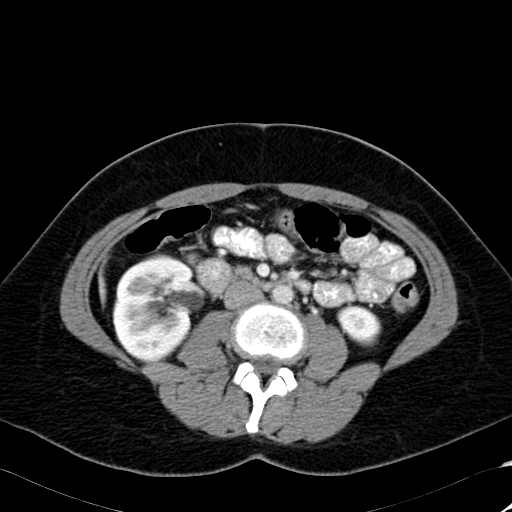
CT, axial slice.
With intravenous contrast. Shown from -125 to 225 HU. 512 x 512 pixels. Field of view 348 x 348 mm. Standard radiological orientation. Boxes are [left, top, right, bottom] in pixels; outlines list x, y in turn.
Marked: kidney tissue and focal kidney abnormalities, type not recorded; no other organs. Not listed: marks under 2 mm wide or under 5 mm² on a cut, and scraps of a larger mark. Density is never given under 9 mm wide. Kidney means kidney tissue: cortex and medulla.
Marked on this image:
Right kidney tissue: [111, 256, 194, 362]; the slice crosses its interpolar region. The left renal parenchyma is at [337, 305, 381, 345], at the level of its lower pole.
No abnormality is recorded in either kidney on this cut.